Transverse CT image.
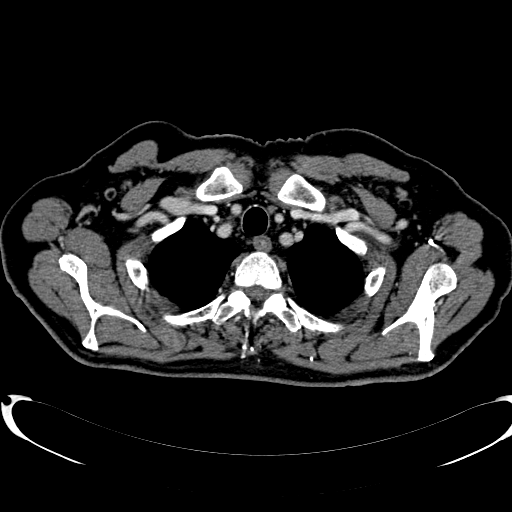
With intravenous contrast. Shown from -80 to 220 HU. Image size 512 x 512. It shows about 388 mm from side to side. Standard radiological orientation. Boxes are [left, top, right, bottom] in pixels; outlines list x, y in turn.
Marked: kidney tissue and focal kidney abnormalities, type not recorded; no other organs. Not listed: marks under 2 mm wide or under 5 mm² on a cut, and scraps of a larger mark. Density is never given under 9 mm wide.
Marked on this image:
No kidney is on this slice, which lies roughly 27 cm above the level of the kidneys.